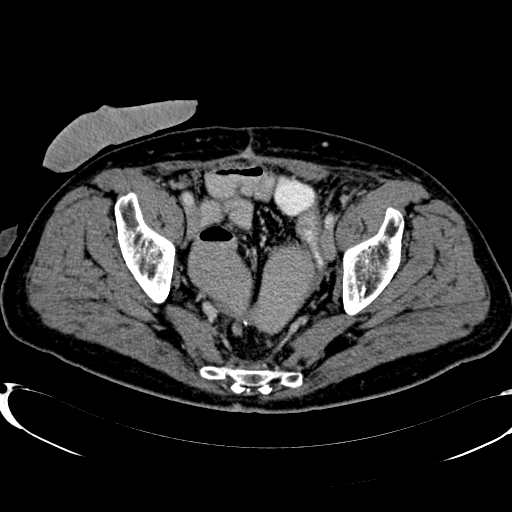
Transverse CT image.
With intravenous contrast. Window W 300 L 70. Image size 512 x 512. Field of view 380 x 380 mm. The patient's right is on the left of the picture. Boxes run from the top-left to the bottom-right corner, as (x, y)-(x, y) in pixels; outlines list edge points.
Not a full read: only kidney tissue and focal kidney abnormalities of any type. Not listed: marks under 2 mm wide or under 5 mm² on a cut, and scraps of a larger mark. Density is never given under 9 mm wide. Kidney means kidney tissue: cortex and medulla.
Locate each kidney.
No kidney is on this slice, which lies about 11 cm below the level of the kidney.
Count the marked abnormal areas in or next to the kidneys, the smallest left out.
None.